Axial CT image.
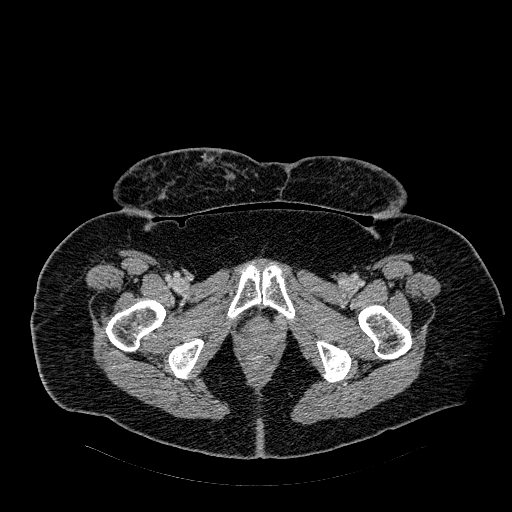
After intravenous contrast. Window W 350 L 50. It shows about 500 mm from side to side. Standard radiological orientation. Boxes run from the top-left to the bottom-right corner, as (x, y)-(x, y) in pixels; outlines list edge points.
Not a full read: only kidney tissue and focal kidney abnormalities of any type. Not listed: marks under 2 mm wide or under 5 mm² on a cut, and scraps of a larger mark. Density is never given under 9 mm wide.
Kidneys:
The slice lies below the level of the kidneys, by about 25 cm; no kidney tissue is cut.